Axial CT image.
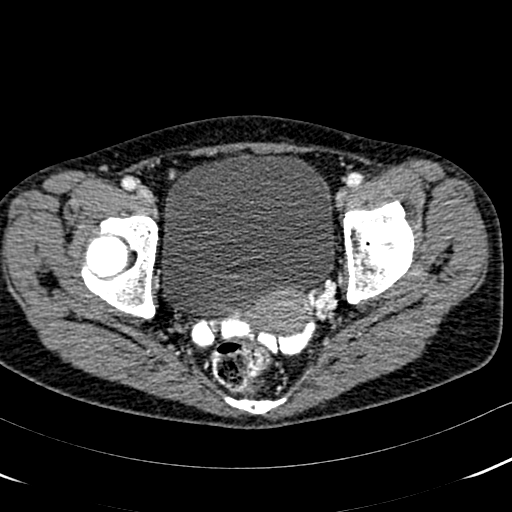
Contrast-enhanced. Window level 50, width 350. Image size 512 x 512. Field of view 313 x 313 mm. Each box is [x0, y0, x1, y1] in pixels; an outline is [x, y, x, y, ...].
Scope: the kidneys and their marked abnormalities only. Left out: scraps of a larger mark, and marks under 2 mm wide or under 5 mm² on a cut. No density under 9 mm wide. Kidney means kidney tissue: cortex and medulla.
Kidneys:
No kidney is on this slice, which lies about 15 cm below the level of the kidneys.